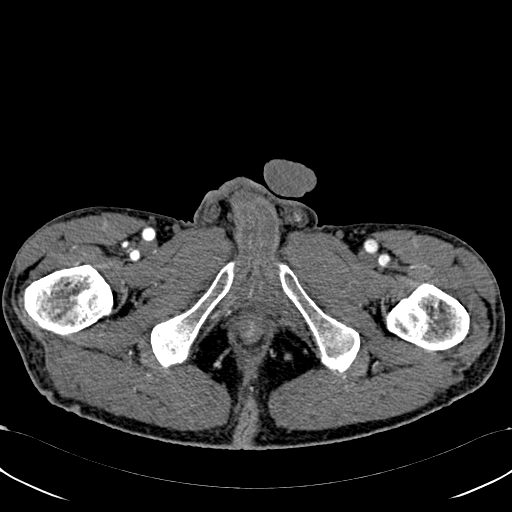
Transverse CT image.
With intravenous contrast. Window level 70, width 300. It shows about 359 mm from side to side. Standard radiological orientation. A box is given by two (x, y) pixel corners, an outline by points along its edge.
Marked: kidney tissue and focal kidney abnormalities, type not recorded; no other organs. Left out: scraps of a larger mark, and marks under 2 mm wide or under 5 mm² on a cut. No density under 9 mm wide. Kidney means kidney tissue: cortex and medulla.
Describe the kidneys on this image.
No kidney is on this slice, which lies roughly 21 cm below the level of the kidney.